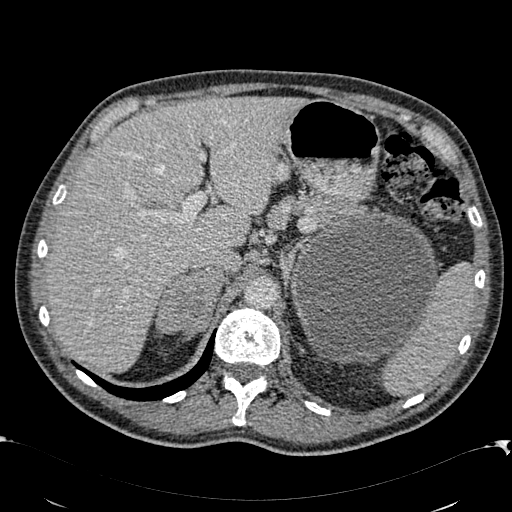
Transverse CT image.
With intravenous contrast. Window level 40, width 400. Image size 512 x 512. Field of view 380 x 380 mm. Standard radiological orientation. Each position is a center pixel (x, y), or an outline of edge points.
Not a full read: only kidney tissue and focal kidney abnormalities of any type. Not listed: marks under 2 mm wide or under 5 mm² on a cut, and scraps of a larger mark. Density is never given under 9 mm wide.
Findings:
This cut lies at the very end of the right kidney. Left kidney tissue: outline (398, 343) (400, 343) (399, 346) (388, 354) (375, 361) (357, 362) (352, 360) (347, 360) (334, 357) (335, 355) (347, 355) (361, 351) (384, 348).
| Finding and side | Description | Size on this cut | Attenuation | Position |
|---|---|---|---|---|
| lesion, left kidney | - | 115 by 101 mm | about 15 HU inside, close to the kidney tissue beside it (about 25 HU) | outline (362, 212) (376, 212) (392, 215) (413, 227) (429, 241) (433, 250) (435, 260) (434, 288) (429, 304) (422, 319) (406, 340) (398, 344) (380, 349) (362, 351) (348, 355) (327, 355) (320, 352) (316, 348) (306, 330) (295, 301) (294, 285) (296, 282) (295, 280) (297, 269) (303, 251) (313, 237) (331, 224) (345, 217) |